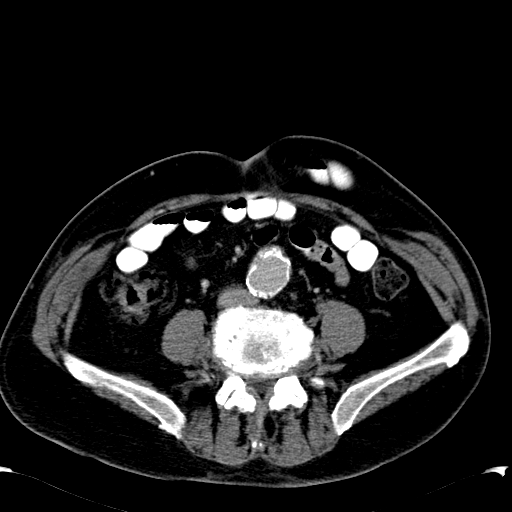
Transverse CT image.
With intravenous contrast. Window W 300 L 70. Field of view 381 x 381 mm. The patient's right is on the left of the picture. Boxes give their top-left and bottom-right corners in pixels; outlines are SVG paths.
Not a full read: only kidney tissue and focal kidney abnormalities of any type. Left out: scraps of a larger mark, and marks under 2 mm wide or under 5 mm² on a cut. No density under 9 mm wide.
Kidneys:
No kidney is on this slice, which lies about 4 cm below the level of the kidneys.